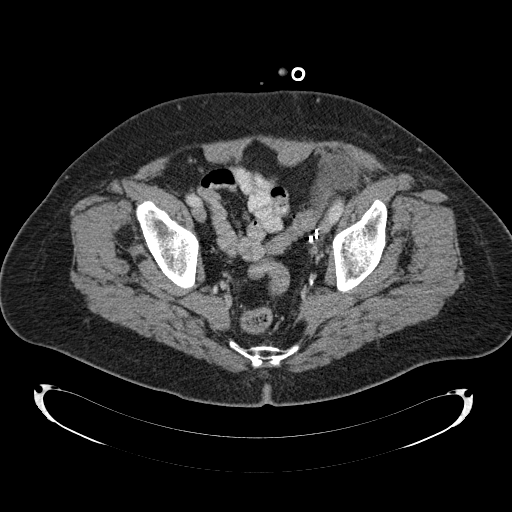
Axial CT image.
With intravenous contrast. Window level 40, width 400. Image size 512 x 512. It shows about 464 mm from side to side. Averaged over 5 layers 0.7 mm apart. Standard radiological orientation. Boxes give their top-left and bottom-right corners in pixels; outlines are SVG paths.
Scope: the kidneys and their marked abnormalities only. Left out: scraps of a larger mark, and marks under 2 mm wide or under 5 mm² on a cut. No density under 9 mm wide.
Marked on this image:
The slice lies below the level of the kidneys, by roughly 15 cm; no kidney tissue is cut.